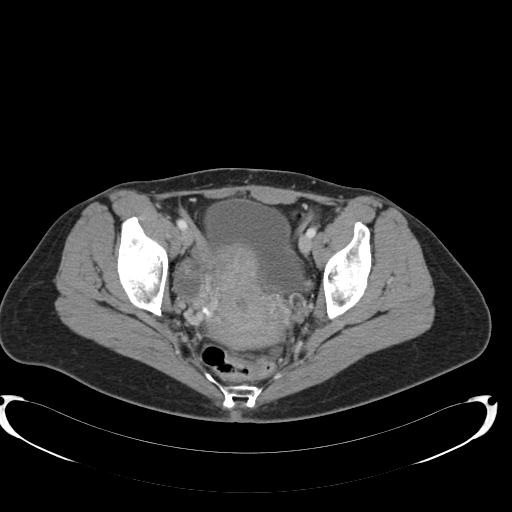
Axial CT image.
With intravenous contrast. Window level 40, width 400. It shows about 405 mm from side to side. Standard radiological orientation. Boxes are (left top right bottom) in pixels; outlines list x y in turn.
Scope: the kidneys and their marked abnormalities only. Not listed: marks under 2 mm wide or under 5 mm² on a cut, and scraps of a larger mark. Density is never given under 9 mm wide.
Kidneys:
The slice lies below the level of the kidney, by about 14 cm; no kidney tissue is cut.